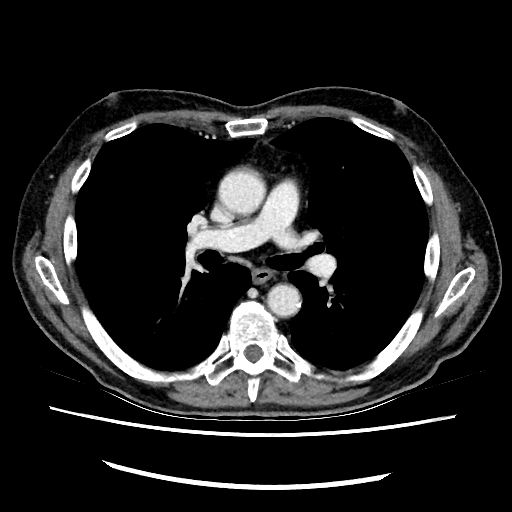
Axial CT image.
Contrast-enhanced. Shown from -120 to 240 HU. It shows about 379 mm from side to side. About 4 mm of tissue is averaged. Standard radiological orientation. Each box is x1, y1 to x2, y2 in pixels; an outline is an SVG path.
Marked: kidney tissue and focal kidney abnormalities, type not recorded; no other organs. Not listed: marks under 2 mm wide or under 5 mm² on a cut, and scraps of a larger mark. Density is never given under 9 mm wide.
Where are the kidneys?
This slice is roughly 16 cm above the level of the kidneys and shows no kidney.
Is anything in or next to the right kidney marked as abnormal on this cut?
No.
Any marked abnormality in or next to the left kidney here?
No.